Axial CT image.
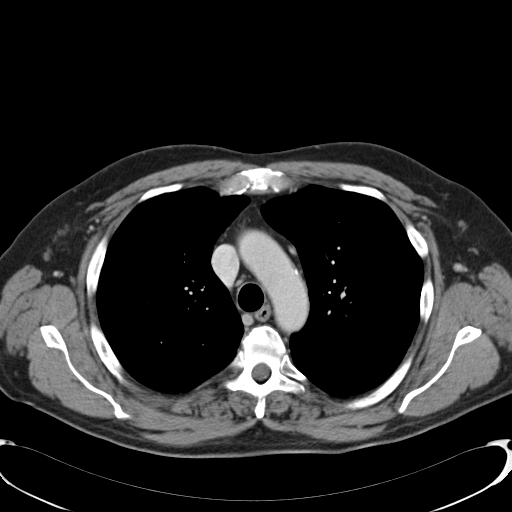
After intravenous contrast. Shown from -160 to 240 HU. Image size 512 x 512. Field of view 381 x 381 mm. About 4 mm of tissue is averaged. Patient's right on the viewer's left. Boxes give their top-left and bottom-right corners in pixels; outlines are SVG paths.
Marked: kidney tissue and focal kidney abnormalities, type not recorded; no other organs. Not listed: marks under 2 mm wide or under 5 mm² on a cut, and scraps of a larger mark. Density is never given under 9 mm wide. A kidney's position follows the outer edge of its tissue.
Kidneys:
No kidney is on this slice, which lies about 21 cm above the level of the kidneys.